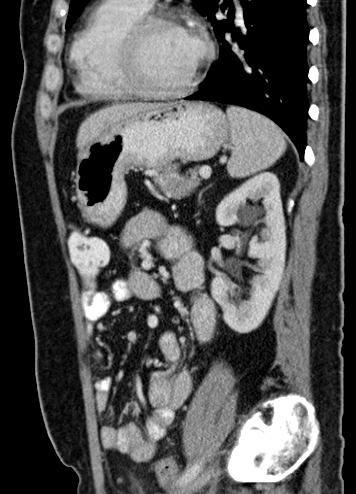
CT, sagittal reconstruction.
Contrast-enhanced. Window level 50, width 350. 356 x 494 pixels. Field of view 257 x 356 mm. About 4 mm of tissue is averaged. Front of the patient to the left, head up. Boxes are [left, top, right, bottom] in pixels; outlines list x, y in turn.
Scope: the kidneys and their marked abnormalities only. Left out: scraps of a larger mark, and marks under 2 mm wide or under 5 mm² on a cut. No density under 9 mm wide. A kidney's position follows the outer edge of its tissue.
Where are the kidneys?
Left kidney tissue: outline [263, 172, 270, 172, 277, 175, 280, 182, 280, 196, 285, 219, 285, 236, 287, 242, 285, 250, 285, 266, 279, 284, 279, 290, 270, 307, 268, 314, 262, 323, 255, 330, 247, 333, 238, 333, 229, 327, 224, 320, 223, 309, 212, 297, 211, 281, 215, 276, 223, 276, 229, 288, 229, 297, 235, 304, 238, 304, 250, 297, 252, 292, 252, 282, 255, 279, 258, 273, 254, 268, 257, 265, 257, 262, 249, 256, 248, 250, 249, 243, 260, 240, 262, 238, 261, 234, 265, 226, 264, 204, 260, 197, 250, 197, 241, 206, 237, 214, 235, 224, 230, 226, 223, 226, 217, 223, 215, 219, 216, 211, 221, 201, 239, 185, 259, 173].
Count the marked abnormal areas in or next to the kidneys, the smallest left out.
None to list on this cut.